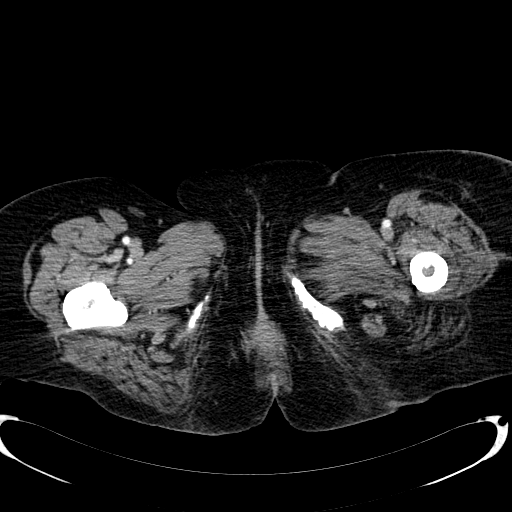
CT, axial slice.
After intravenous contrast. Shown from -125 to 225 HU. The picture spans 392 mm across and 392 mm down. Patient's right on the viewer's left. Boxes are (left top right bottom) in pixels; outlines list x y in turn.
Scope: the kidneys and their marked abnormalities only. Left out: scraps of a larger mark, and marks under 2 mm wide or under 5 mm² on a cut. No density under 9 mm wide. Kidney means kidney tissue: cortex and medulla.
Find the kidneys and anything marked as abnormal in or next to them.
No kidney is on this slice, which lies about 25 cm below the level of the kidneys.